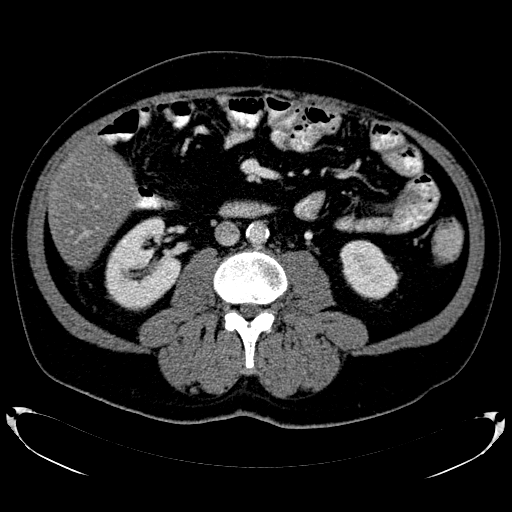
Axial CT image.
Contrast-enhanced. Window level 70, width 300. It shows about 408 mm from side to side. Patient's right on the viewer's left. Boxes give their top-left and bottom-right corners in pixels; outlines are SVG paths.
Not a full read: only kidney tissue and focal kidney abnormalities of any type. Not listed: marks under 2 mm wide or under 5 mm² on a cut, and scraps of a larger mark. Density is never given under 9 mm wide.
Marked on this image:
Right kidney tissue: x1=105 y1=216 x2=183 y2=311, at the level of its mid portion. Left kidney x1=339 y1=239 x2=400 y2=301, cut through its lower pole.
No abnormality is recorded in either kidney on this cut.